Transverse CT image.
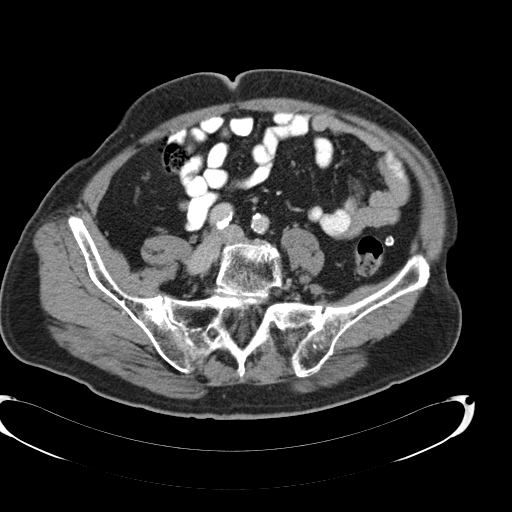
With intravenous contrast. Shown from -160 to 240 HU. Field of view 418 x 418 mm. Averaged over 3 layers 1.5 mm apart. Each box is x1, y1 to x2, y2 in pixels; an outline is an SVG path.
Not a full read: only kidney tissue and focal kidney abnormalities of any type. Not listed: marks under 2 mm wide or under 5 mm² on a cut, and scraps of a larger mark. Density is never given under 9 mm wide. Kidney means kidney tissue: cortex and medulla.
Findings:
No kidney is on this slice, which lies roughly 6 cm below the level of the kidneys.